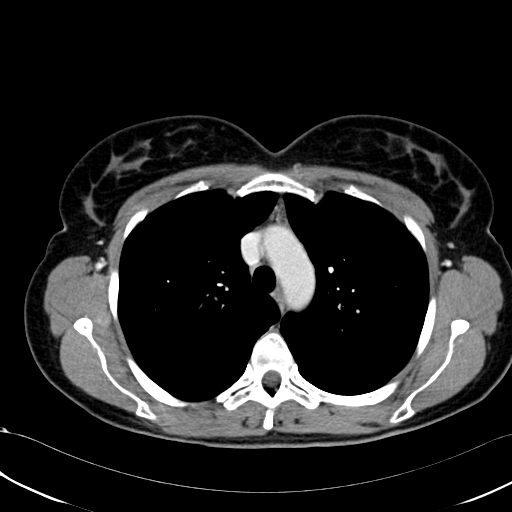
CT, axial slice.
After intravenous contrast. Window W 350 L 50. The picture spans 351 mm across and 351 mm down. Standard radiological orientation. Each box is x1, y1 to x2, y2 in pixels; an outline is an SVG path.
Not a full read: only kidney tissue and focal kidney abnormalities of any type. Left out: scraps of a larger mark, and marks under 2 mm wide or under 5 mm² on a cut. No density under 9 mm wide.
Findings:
This slice is about 16 cm above the level of the kidneys and shows no kidney.